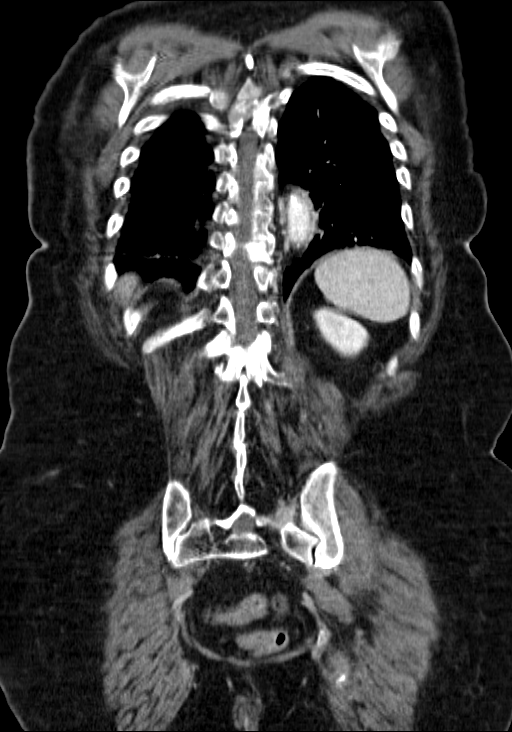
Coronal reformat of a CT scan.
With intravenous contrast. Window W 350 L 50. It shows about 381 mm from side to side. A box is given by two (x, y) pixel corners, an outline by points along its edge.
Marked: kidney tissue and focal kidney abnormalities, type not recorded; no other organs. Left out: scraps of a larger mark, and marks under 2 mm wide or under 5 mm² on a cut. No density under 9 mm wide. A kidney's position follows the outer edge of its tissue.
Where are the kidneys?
No right kidney on this image. Left kidney tissue: outline (323, 308) (330, 308) (343, 316) (346, 316) (356, 321) (364, 328) (367, 332) (368, 340) (364, 348) (359, 353) (355, 355) (345, 355) (337, 351) (328, 343) (321, 333) (315, 319) (316, 312).
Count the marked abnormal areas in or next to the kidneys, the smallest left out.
None.
No focal abnormality is marked in the left kidney on this image.